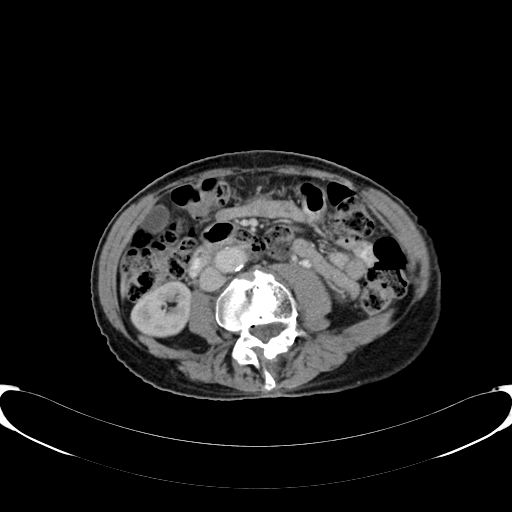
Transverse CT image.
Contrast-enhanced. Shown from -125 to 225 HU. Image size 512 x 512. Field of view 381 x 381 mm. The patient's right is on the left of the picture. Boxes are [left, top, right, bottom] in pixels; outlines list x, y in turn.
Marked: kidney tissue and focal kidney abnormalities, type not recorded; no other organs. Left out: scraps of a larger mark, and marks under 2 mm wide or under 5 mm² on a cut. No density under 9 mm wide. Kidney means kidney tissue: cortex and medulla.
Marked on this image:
The right renal parenchyma is at [129, 280, 193, 339]; the slice crosses its lower pole. Left kidney tissue: [324, 279, 346, 298].
No focal abnormality is marked in the left kidney on this image.